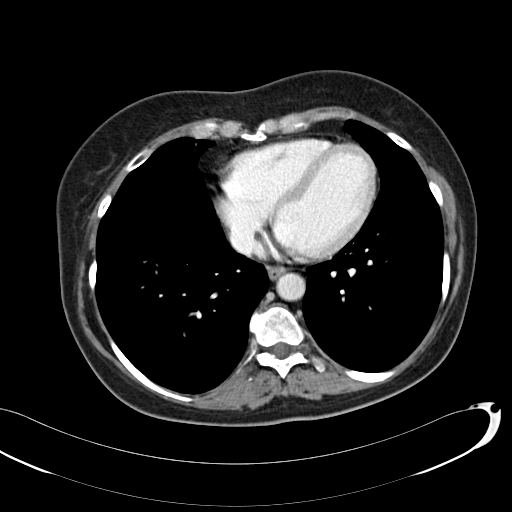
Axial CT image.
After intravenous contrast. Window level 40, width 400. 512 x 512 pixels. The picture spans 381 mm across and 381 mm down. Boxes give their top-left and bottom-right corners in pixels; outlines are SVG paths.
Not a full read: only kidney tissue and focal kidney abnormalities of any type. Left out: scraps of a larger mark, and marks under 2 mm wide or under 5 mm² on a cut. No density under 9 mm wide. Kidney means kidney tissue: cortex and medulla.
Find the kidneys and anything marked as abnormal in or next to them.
The slice lies above the level of the kidneys, by about 10 cm; no kidney tissue is cut.